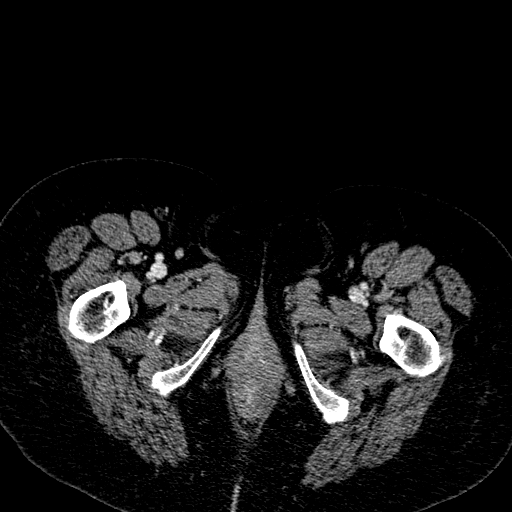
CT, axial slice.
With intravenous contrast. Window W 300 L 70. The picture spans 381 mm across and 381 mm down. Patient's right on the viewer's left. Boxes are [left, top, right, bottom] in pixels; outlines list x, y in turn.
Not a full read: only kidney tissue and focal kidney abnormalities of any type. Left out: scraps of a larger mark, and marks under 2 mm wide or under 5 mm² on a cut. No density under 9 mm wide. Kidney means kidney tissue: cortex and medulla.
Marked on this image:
This slice is roughly 20 cm below the level of the kidneys and shows no kidney.